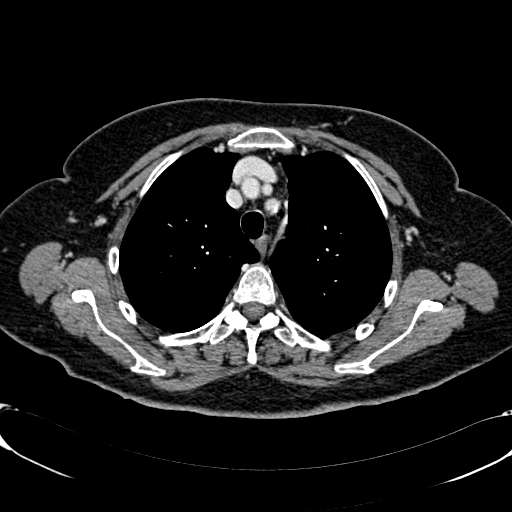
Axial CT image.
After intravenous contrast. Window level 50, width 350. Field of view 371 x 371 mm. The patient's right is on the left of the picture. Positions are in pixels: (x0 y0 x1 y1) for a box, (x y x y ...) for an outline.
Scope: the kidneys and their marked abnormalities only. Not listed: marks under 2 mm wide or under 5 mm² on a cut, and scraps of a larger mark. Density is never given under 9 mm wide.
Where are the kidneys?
This slice is about 18 cm above the level of the kidneys and shows no kidney.
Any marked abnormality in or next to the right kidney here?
No.
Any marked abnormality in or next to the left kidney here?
No.